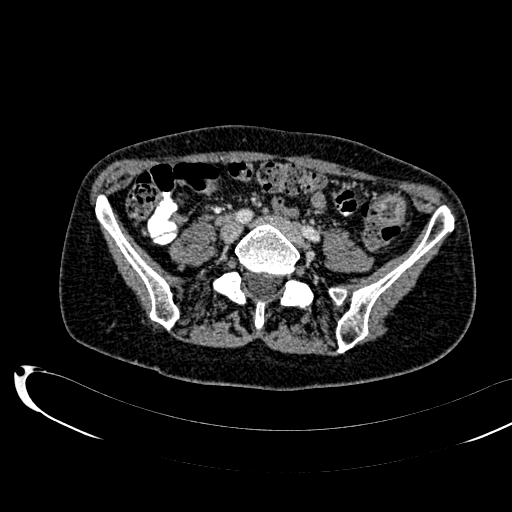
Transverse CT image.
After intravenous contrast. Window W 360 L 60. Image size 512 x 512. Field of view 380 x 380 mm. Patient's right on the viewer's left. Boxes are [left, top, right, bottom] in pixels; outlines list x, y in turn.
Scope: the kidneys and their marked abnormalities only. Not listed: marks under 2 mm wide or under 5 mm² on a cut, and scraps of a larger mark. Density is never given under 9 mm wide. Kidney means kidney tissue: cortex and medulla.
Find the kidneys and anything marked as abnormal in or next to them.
This slice is about 6 cm below the level of the kidneys and shows no kidney.